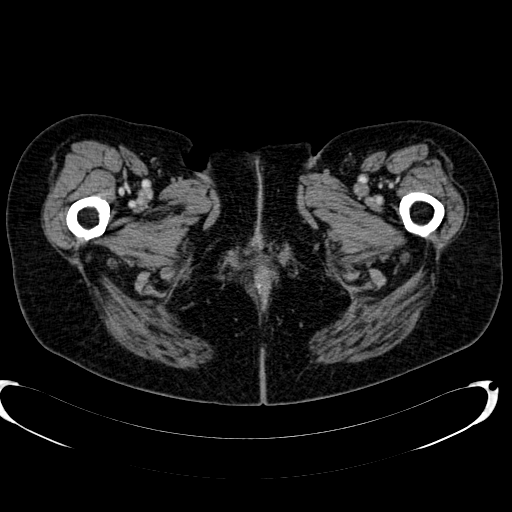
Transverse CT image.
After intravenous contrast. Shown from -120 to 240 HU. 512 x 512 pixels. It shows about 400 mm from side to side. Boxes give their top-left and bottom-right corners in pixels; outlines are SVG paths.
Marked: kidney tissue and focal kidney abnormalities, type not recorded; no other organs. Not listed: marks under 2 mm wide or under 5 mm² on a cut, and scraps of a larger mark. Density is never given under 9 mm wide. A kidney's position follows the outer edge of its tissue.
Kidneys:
No kidney is on this slice, which lies roughly 21 cm below the level of the kidneys.